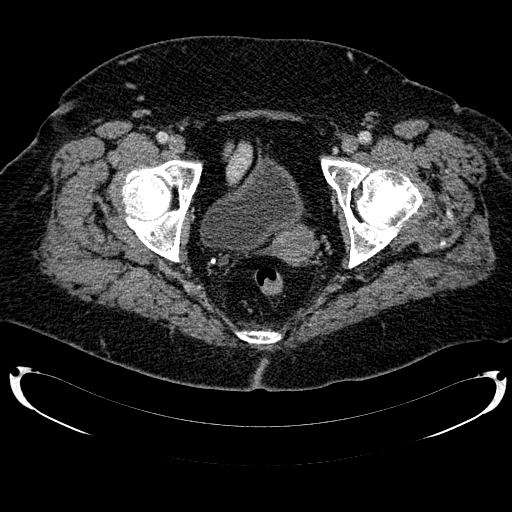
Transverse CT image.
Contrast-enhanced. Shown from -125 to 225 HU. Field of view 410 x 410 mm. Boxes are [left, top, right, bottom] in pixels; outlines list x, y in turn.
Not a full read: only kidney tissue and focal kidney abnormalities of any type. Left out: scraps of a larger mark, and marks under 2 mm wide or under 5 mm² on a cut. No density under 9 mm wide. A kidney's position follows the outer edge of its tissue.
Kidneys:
No kidney is on this slice, which lies about 15 cm below the level of the kidney.